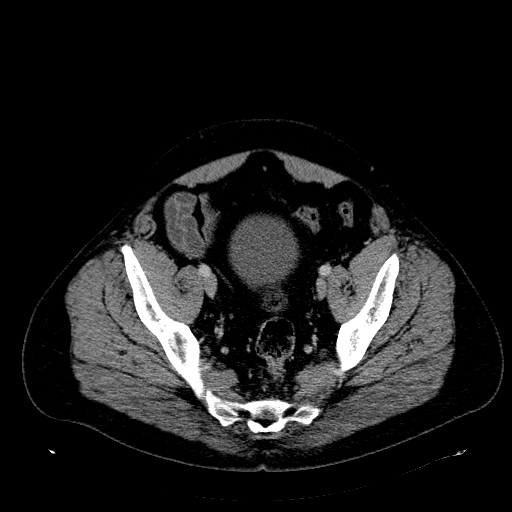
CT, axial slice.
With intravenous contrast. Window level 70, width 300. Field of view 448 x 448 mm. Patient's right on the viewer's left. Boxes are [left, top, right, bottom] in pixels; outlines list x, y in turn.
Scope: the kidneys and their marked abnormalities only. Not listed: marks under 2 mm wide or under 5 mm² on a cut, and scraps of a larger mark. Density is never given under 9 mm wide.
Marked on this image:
The slice lies below the level of the kidneys, by roughly 15 cm; no kidney tissue is cut.